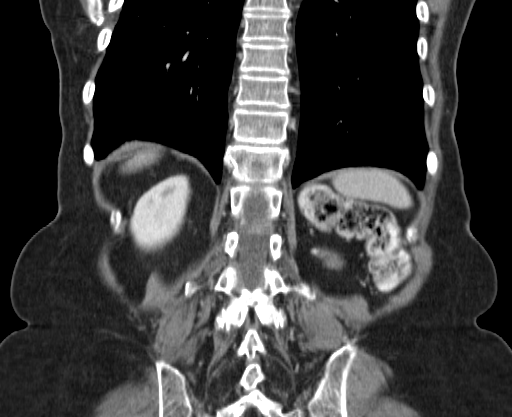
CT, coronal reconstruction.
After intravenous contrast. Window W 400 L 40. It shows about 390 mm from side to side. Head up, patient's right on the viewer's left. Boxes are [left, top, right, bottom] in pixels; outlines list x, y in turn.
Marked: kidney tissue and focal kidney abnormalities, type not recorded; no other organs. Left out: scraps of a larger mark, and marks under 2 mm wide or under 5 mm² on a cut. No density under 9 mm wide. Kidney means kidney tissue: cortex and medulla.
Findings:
The right renal parenchyma is at [129, 174, 190, 250]. The left kidney is not seen on this cut.
No focal abnormality is recorded in the right kidney on this cut.